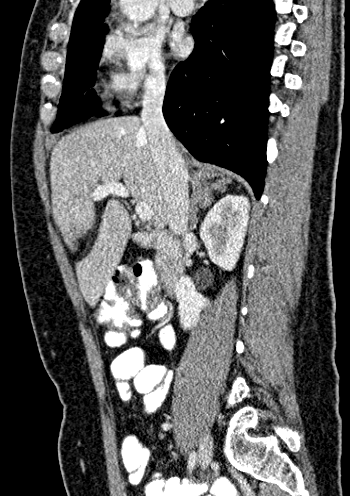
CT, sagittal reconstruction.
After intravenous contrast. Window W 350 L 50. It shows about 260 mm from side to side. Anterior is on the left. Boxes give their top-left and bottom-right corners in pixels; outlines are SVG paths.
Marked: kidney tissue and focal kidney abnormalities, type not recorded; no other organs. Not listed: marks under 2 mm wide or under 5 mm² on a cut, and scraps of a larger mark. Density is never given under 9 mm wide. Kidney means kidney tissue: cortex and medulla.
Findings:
Right kidney tissue: in two parts, outline M183 275H187L190 278L197 291L204 297L202 314L194 322L193 328H184L179 304L177 300V288L179 284V280Z and outline M227 196H242L249 200L248 222L245 227V234L242 240V245L238 252L237 259L232 268L230 269L221 267L211 259L207 253L206 246L200 235V229L203 220L213 207L220 200Z.
No focal abnormality is recorded in the right kidney on this cut.